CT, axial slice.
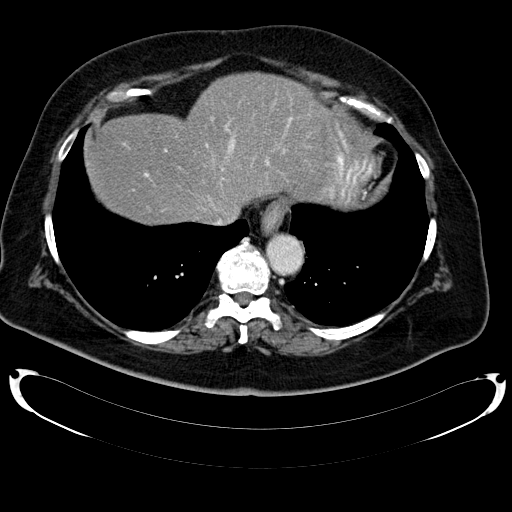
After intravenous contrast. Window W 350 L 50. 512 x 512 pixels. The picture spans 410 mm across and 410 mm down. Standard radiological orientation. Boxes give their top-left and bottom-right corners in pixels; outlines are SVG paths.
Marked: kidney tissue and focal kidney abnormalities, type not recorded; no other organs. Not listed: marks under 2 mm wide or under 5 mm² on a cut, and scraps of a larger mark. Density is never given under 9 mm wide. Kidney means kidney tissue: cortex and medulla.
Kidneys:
No kidney is on this slice, which lies roughly 9 cm above the level of the kidney.